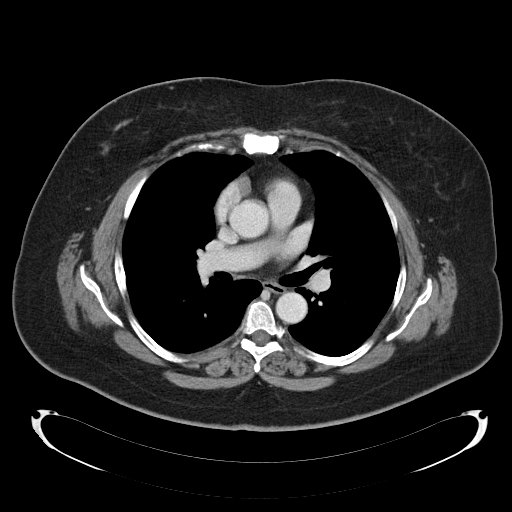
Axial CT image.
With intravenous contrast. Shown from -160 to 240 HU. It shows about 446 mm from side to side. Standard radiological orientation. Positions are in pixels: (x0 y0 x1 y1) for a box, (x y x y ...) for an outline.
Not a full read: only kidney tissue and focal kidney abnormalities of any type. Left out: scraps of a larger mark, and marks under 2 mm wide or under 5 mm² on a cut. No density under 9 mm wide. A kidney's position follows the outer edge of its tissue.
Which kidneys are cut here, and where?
This slice is roughly 15 cm above the level of the kidneys and shows no kidney.
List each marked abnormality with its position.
None.